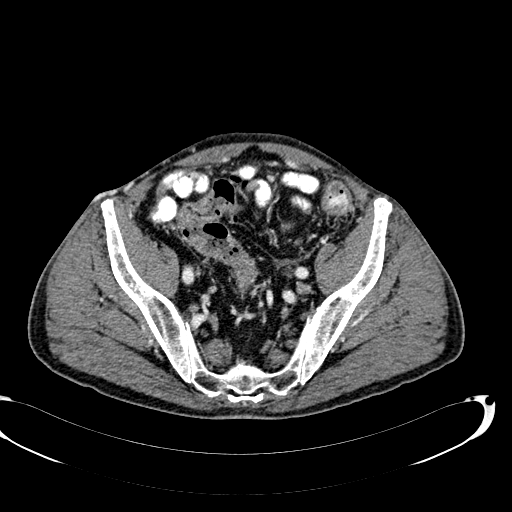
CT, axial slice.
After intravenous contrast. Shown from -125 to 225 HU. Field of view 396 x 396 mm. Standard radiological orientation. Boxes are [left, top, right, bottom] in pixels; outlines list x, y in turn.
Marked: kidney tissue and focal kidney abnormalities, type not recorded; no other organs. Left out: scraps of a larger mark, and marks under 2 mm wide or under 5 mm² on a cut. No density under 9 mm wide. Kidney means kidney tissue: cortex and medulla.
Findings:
This slice is roughly 10 cm below the level of the kidney and shows no kidney.